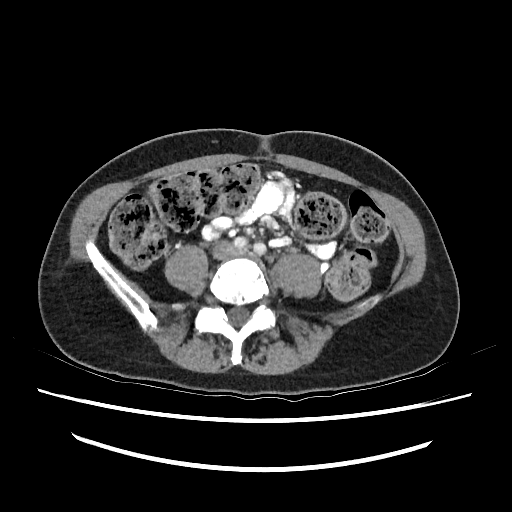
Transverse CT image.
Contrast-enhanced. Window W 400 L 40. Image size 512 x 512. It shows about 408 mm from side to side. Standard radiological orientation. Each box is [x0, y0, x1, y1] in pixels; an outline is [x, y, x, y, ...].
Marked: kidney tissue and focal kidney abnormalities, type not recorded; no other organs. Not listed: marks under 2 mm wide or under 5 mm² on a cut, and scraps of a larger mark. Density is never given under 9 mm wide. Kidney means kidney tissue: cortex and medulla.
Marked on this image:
The slice lies below the level of the kidneys, by roughly 3 cm; no kidney tissue is cut.